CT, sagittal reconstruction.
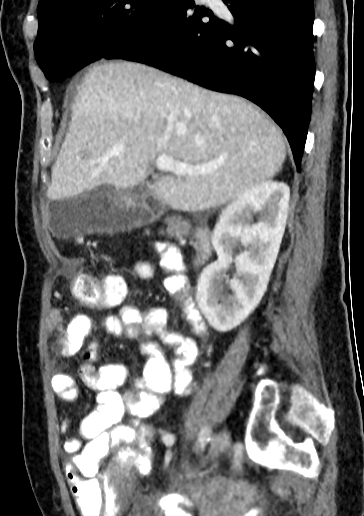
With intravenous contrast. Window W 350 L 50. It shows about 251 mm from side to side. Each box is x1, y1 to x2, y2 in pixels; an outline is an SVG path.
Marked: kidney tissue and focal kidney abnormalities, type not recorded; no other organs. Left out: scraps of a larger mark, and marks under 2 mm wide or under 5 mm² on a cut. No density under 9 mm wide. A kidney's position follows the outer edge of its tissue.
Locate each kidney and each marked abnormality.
Right kidney x1=195 y1=181 x2=292 y2=334.
The right kidney shows no marked abnormality here.